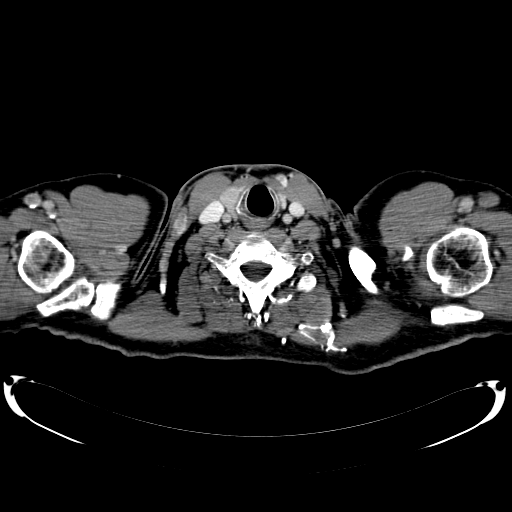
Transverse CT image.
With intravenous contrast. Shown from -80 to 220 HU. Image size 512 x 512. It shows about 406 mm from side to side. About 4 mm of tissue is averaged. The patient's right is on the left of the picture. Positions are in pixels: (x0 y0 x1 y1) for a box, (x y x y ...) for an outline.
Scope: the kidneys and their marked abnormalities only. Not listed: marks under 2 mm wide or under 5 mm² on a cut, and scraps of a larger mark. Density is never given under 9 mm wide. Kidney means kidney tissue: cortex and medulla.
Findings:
This slice is roughly 32 cm above the level of the kidneys and shows no kidney.